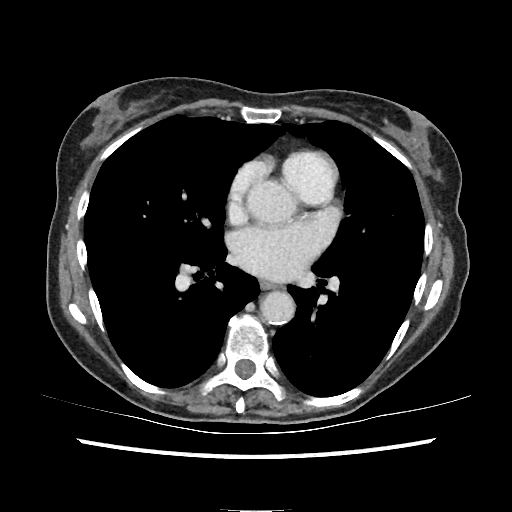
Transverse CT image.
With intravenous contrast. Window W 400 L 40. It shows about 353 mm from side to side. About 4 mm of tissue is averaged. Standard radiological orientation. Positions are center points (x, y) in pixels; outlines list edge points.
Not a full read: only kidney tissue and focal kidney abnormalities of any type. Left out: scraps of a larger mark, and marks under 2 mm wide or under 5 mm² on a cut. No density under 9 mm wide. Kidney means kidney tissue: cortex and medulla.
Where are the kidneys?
No kidney is on this slice, which lies about 12 cm above the level of the kidneys.
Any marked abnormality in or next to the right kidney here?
No.
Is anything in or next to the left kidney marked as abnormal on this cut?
No.